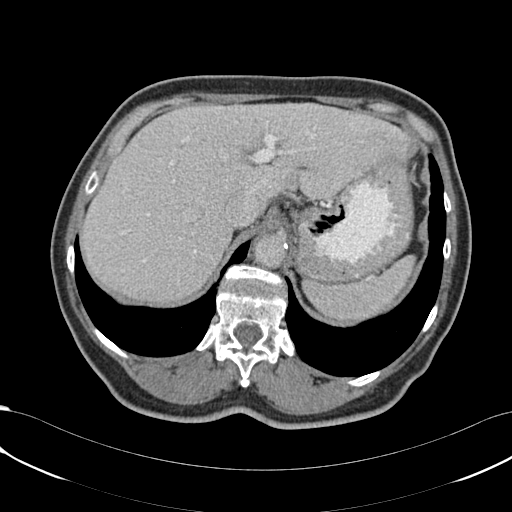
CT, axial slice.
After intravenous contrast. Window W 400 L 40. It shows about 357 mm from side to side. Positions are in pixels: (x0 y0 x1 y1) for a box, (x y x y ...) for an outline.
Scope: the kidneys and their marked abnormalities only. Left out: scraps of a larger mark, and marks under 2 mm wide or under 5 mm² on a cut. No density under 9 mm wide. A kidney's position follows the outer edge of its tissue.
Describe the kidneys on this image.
No kidney is on this slice, which lies about 4 cm above the level of the kidneys.